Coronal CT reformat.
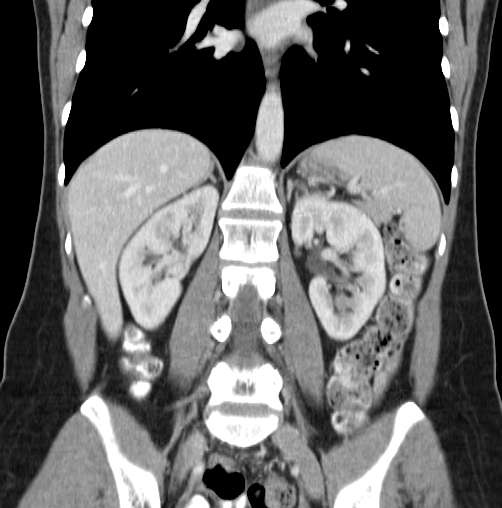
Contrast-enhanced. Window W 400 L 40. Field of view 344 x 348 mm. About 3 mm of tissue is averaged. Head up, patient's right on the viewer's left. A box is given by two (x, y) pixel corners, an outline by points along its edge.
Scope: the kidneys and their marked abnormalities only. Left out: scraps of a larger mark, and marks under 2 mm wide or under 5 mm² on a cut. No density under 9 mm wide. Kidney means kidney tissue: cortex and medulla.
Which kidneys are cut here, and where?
Right kidney tissue: outline (207, 185) (214, 187) (219, 195) (218, 205) (214, 216) (214, 222) (212, 225) (211, 232) (209, 234) (208, 243) (200, 256) (194, 260) (190, 265) (185, 277) (180, 284) (180, 294) (165, 320) (157, 328) (153, 330) (146, 330) (135, 321) (123, 291) (122, 283) (120, 280) (120, 260) (122, 254) (132, 238) (155, 214) (187, 193). Left kidney tissue: outline (304, 196) (315, 196) (330, 201) (346, 203) (356, 206) (378, 230) (383, 242) (384, 268) (386, 274) (385, 290) (368, 320) (356, 335) (351, 339) (347, 339) (345, 341) (332, 339) (327, 334) (311, 303) (310, 283) (315, 276) (321, 275) (326, 279) (329, 284) (330, 294) (334, 298) (339, 297) (343, 300) (348, 300) (351, 298) (353, 294) (353, 287) (358, 277) (358, 275) (351, 270) (351, 255) (343, 254) (333, 247) (327, 240) (325, 230) (320, 225) (319, 225) (316, 228) (312, 237) (304, 244) (298, 246) (292, 240) (292, 212) (297, 201).
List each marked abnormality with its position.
No focal lesion is recorded in either kidney on this cut.